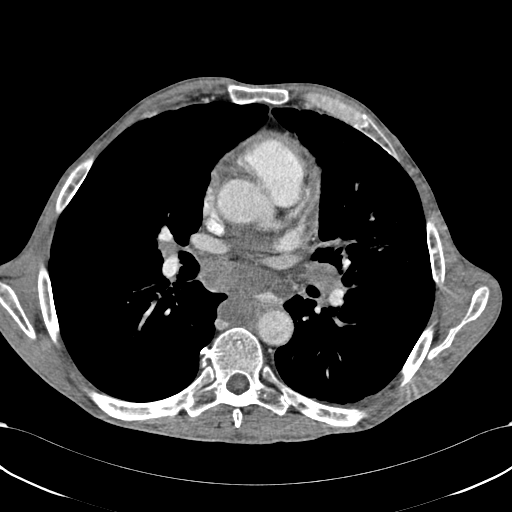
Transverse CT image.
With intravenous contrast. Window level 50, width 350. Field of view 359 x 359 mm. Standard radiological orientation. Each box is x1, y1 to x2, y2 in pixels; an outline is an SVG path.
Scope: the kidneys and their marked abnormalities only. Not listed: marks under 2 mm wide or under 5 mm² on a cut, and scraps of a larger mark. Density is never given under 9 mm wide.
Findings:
No kidney is on this slice, which lies about 17 cm above the level of the kidney.